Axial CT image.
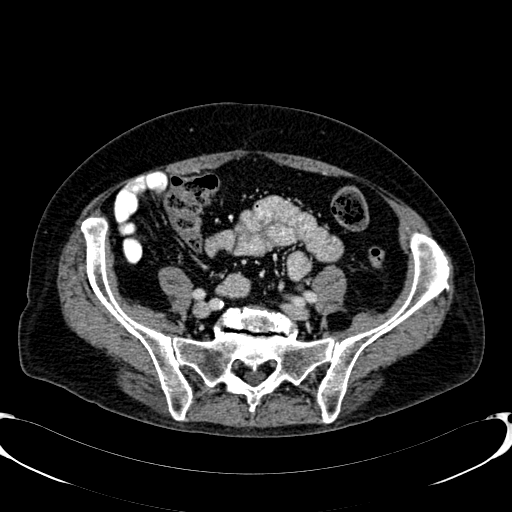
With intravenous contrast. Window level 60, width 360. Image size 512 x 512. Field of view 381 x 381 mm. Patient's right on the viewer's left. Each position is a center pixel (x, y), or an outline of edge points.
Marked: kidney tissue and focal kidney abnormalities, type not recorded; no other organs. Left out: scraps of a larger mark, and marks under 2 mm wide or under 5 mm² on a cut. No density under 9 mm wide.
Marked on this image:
The slice lies below the level of the kidney, by about 4 cm; no kidney tissue is cut.